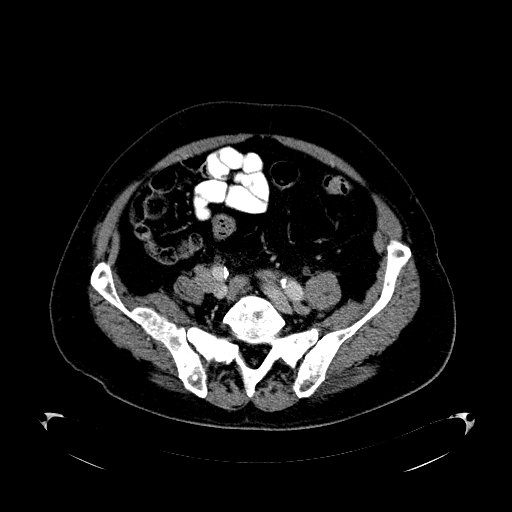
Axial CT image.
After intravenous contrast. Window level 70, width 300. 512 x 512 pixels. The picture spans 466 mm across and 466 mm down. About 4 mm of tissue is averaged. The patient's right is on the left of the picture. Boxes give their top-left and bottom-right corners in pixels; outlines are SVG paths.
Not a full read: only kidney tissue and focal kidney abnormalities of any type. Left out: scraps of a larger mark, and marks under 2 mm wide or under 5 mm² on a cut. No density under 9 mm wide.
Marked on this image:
No kidney is on this slice, which lies about 10 cm below the level of the kidneys.